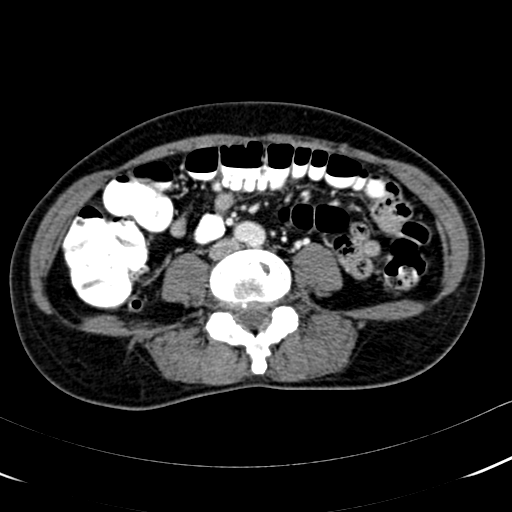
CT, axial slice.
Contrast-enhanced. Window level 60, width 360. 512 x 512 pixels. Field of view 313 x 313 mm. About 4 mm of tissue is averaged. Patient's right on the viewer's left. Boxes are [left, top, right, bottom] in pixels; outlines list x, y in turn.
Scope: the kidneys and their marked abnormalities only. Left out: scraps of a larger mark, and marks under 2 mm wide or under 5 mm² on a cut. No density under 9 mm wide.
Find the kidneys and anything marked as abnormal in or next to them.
This slice is about 3 cm below the level of the kidneys and shows no kidney.